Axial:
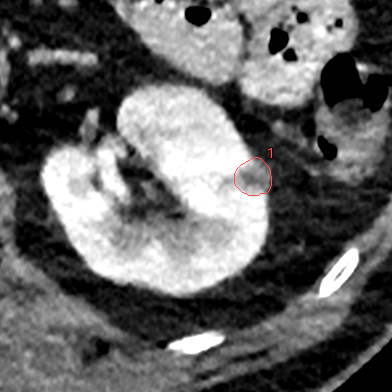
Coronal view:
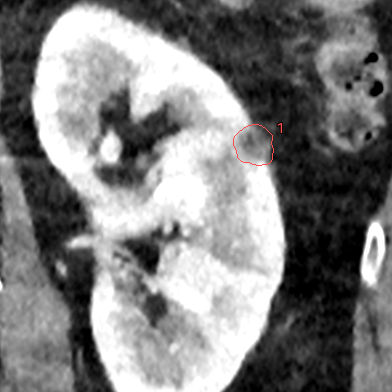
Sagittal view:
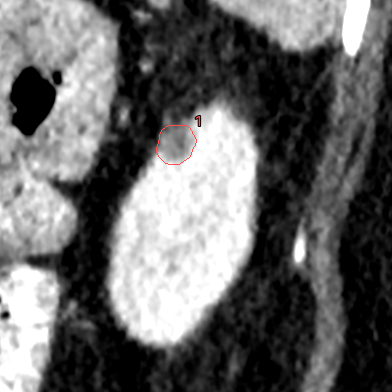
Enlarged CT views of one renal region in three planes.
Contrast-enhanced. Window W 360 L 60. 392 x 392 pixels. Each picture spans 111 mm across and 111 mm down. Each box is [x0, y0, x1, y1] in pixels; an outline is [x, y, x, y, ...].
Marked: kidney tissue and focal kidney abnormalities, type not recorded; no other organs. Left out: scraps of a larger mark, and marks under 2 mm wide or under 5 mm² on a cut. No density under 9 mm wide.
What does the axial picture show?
Left kidney tissue: outline [151, 85, 190, 88, 201, 91, 209, 99, 213, 100, 223, 110, 226, 118, 253, 159, 237, 172, 237, 185, 243, 191, 251, 194, 266, 192, 268, 195, 266, 199, 266, 236, 257, 253, 244, 266, 240, 267, 236, 274, 231, 274, 225, 277, 222, 282, 217, 282, 214, 285, 198, 288, 187, 295, 165, 295, 161, 290, 139, 285, 136, 282, 123, 282, 115, 277, 99, 274, 91, 266, 88, 266, 82, 255, 72, 246, 69, 234, 62, 226, 58, 212, 51, 205, 48, 191, 43, 183, 42, 172, 45, 159, 56, 147, 67, 144, 82, 147, 93, 153, 98, 189, 113, 200, 129, 218, 137, 221, 169, 219, 176, 221, 183, 212, 183, 202, 159, 170, 151, 164, 147, 157, 134, 147, 131, 147, 121, 137, 117, 129, 117, 110, 120, 102, 131, 91].
1. 10 x 10 mm abnormality of the left kidney, lateral part, mean about 50 HU, lower than the kidney tissue beside it (about 230 HU).
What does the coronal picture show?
Left kidney tissue: outline [85, 6, 114, 10, 127, 22, 174, 44, 213, 70, 242, 104, 250, 120, 250, 126, 235, 141, 239, 156, 243, 160, 254, 163, 269, 163, 272, 167, 274, 190, 277, 202, 281, 207, 284, 228, 284, 270, 276, 290, 270, 298, 266, 319, 254, 346, 245, 355, 233, 378, 220, 391, 116, 391, 98, 355, 91, 316, 96, 263, 89, 243, 86, 211, 79, 197, 56, 170, 41, 143, 33, 100, 34, 89, 37, 85, 40, 52, 44, 42, 51, 30, 65, 15].
1. Abnormality of the left kidney, lateral part, 12 x 11 mm.
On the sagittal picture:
Left kidney tissue: outline [213, 110, 229, 110, 246, 127, 256, 152, 250, 241, 237, 272, 226, 291, 185, 336, 179, 340, 167, 341, 162, 344, 145, 341, 132, 333, 121, 322, 112, 306, 110, 297, 109, 283, 113, 239, 117, 231, 120, 212, 155, 158, 159, 157, 169, 163, 178, 163, 190, 154, 194, 144, 194, 138, 191, 134, 192, 123].
1. The left kidney has an abnormality of 12 x 10 mm, anterior part.
Axial [234, 157, 272, 196], coronal [233, 124, 274, 166] and sagittal [156, 125, 197, 165] show the same abnormality: left kidney, lateral part, at the junction of the mid portion and upper pole, 11 mm wide, 11 mm deep and 11 mm tall on these cuts.